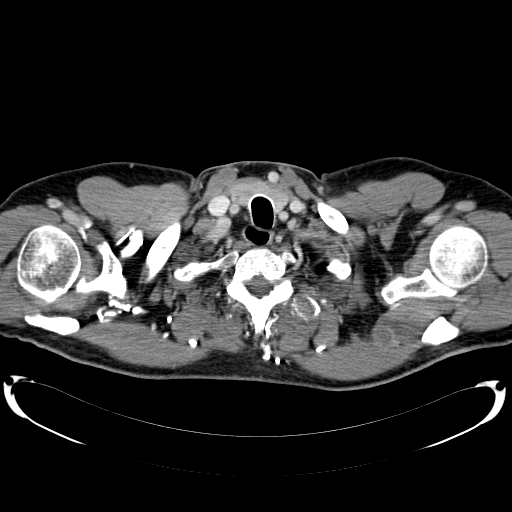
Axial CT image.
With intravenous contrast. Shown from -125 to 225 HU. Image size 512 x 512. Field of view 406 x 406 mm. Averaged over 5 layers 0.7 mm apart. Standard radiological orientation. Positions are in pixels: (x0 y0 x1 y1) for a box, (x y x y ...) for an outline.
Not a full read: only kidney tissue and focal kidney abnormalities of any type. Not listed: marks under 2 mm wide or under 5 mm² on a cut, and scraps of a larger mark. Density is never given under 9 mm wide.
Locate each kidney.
This slice is roughly 30 cm above the level of the kidneys and shows no kidney.
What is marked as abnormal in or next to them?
None.